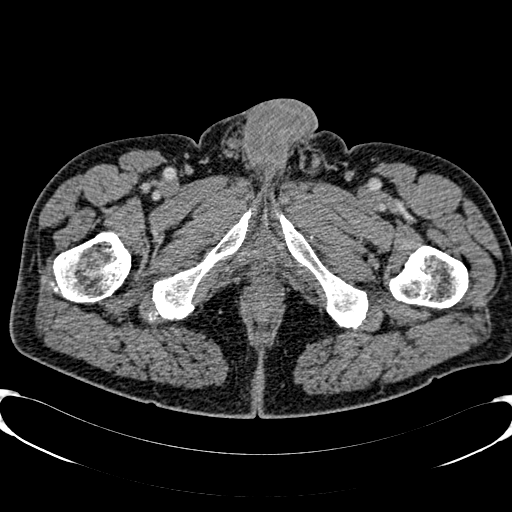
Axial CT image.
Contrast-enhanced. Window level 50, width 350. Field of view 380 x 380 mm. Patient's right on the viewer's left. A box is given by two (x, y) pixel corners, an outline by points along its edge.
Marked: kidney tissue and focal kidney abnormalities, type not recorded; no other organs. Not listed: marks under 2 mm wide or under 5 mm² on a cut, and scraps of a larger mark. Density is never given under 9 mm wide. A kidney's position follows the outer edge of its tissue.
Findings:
This slice is roughly 22 cm below the level of the kidneys and shows no kidney.